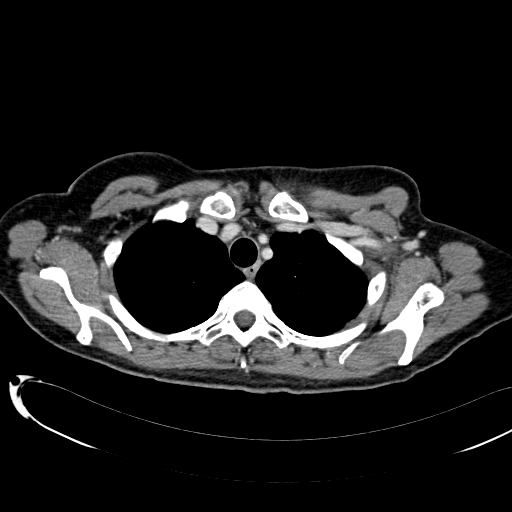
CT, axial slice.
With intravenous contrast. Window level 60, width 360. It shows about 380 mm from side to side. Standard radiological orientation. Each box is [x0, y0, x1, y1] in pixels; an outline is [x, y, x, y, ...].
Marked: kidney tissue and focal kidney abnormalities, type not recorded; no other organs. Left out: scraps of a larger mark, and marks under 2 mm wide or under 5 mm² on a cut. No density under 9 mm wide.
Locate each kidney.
No kidney is on this slice, which lies roughly 22 cm above the level of the kidneys.
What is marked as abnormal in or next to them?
None.